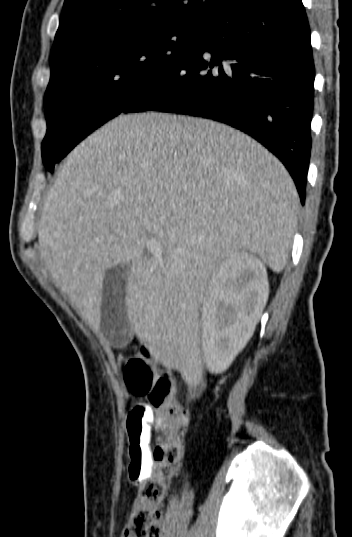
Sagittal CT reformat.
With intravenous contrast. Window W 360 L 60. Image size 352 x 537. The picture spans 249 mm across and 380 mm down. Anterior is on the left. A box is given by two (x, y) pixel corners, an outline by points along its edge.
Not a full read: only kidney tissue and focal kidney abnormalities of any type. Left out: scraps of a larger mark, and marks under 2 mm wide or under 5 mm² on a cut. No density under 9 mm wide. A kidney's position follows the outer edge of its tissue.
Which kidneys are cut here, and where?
The right renal parenchyma is at (200, 248)-(271, 375).
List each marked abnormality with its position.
No focal abnormality is marked in the right kidney on this image.